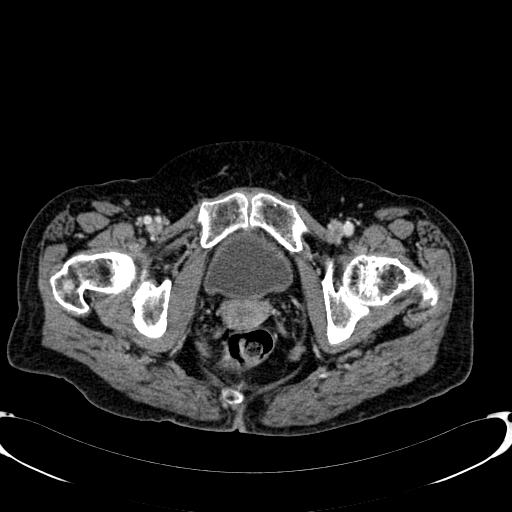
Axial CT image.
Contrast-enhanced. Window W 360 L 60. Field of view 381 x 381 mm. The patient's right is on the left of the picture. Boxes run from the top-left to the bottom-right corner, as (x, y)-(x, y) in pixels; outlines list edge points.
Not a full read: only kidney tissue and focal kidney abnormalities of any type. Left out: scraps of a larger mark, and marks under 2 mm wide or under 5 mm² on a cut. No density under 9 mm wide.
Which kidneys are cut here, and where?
No kidney is on this slice, which lies about 15 cm below the level of the kidney.
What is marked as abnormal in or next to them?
None.